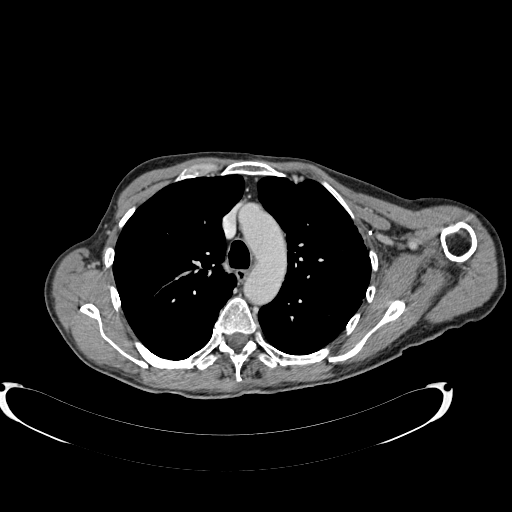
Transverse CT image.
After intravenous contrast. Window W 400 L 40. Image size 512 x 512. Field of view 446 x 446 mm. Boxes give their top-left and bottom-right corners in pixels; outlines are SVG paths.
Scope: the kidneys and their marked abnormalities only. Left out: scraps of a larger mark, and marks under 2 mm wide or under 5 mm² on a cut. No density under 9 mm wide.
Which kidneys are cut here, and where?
This slice is roughly 21 cm above the level of the kidneys and shows no kidney.
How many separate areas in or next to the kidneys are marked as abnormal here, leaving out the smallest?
None.